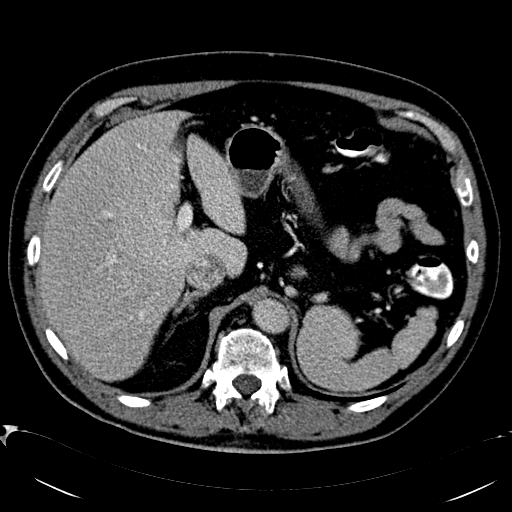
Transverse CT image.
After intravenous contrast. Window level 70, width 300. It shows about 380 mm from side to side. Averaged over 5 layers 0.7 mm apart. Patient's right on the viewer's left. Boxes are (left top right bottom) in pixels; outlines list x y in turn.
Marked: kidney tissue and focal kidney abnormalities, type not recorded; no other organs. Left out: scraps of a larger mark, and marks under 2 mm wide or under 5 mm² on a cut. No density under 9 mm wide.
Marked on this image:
No kidney is on this slice, which lies less than 3 cm above the level of the kidney.